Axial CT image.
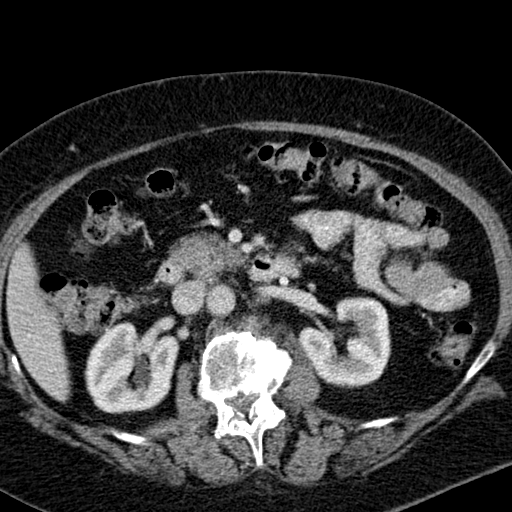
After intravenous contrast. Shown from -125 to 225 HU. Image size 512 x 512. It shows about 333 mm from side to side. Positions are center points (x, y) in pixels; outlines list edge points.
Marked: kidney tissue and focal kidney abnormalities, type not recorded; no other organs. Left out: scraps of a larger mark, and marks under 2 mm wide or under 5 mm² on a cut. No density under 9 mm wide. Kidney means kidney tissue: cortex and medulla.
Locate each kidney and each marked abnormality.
Right kidney tissue: outline (118, 324) (131, 324) (132, 326) (134, 326) (135, 329) (135, 364) (132, 368) (132, 371) (129, 373) (128, 378) (126, 379) (129, 385) (133, 389) (136, 389) (141, 384) (147, 383) (149, 380) (152, 363) (150, 351) (152, 341) (160, 340) (163, 337) (174, 337) (177, 340) (178, 352) (177, 358) (175, 359) (174, 371) (172, 372) (171, 380) (169, 381) (169, 389) (165, 397) (162, 398) (157, 404) (155, 404) (151, 408) (147, 408) (146, 410) (124, 411) (118, 412) (117, 414) (109, 414) (108, 412) (100, 409) (95, 404) (94, 398) (88, 391) (88, 382) (86, 381) (86, 367) (88, 366) (89, 355) (91, 354) (91, 351) (94, 348) (95, 344) (97, 343) (97, 341) (106, 333) (109, 327) (114, 327). Left kidney tissue: outline (347, 298) (371, 298) (372, 300) (378, 301) (386, 309) (387, 320) (389, 321) (389, 334) (391, 335) (391, 354) (387, 359) (386, 367) (384, 368) (383, 374) (380, 376) (380, 378) (373, 381) (372, 383) (362, 384) (361, 386) (344, 386) (343, 384) (329, 383) (328, 381) (324, 380) (318, 374) (314, 365) (311, 363) (308, 356) (304, 352) (304, 348) (301, 346) (300, 339) (298, 337) (300, 336) (300, 332) (303, 329) (305, 329) (306, 327) (312, 327) (316, 331) (324, 332) (332, 338) (332, 340) (334, 341) (335, 350) (337, 351) (339, 357) (346, 357) (347, 343) (351, 338) (356, 338) (360, 334) (357, 325) (353, 321) (341, 321) (338, 318) (337, 304) (340, 301) (346, 300), cut through its interpolar region.
No focal abnormality is marked in either kidney on this image.